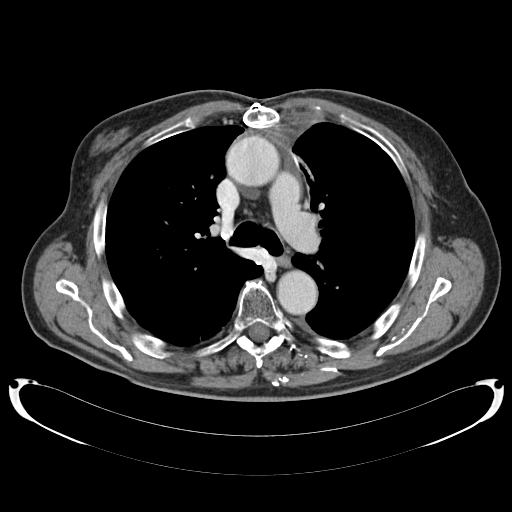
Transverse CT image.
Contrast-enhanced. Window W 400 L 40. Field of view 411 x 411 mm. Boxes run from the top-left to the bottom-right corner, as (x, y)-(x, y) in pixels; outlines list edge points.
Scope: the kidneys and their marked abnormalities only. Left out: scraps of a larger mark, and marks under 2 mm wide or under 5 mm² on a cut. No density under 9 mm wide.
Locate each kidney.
This slice is about 17 cm above the level of the kidneys and shows no kidney.
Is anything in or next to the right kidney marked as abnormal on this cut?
No.
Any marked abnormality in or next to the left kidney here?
No.